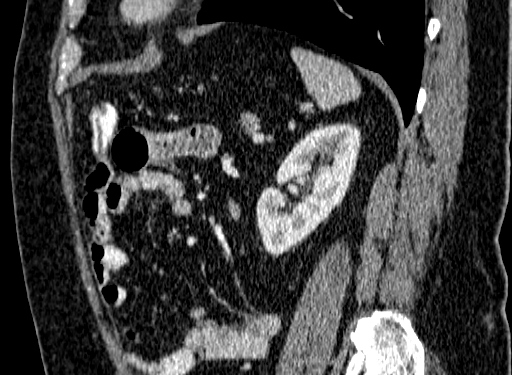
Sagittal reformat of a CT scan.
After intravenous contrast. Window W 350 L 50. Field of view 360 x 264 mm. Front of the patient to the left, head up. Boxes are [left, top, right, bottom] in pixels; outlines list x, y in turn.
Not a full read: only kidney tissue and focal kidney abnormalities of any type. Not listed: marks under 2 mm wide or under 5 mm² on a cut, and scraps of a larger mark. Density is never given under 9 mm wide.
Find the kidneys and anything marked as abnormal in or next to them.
Left kidney tissue: outline [332, 123, 352, 123, 360, 130, 361, 136, 360, 147, 358, 149, 357, 155, 357, 163, 354, 168, 353, 177, 348, 185, 344, 197, 323, 222, 312, 231, 304, 241, 293, 246, 280, 256, 272, 256, 263, 244, 259, 228, 257, 226, 257, 203, 259, 201, 259, 198, 266, 188, 277, 187, 286, 197, 286, 205, 280, 211, 282, 213, 291, 213, 297, 205, 303, 200, 305, 200, 311, 194, 316, 179, 320, 172, 328, 166, 333, 160, 331, 158, 327, 158, 321, 154, 311, 164, 311, 170, 307, 175, 301, 175, 299, 177, 290, 179, 285, 184, 277, 183, 276, 174, 283, 159, 292, 150, 294, 145, 300, 141, 304, 136, 306, 136, 309, 132, 311, 132, 314, 128, 318, 128, 320, 126, 327, 126].
The left kidney shows no marked focal abnormality here.